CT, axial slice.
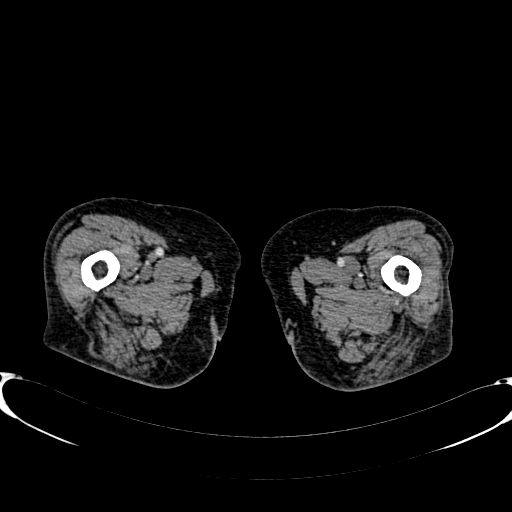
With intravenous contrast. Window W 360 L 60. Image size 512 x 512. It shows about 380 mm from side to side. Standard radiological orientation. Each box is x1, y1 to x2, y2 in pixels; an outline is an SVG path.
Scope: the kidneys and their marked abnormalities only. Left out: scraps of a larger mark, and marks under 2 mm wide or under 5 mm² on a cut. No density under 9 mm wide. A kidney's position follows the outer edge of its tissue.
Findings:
This slice is roughly 23 cm below the level of the kidney and shows no kidney.